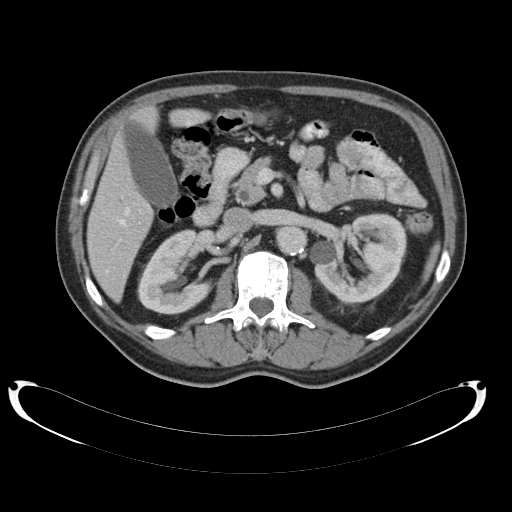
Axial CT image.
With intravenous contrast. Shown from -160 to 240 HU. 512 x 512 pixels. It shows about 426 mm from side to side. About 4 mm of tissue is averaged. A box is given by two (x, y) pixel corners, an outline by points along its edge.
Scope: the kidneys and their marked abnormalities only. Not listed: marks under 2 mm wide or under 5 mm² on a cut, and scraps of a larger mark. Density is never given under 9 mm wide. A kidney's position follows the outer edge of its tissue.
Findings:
Right kidney tissue: (137, 228)-(213, 317), cut through its middle third. Left kidney tissue: outline (374, 214) (384, 214) (390, 216) (401, 225) (405, 235) (405, 249) (403, 258) (392, 282) (380, 294) (372, 299) (362, 302) (350, 303) (343, 301) (333, 294) (318, 278) (315, 265) (328, 265) (335, 261) (336, 268) (348, 282) (355, 283) (361, 280) (369, 270) (369, 261) (365, 246) (367, 243) (373, 243) (378, 241) (380, 238) (380, 234) (377, 231) (366, 231) (358, 233) (354, 228) (354, 220) (360, 216).
2.5 x 2.2 cm focal abnormality of the left kidney, medial part, at (307, 239)-(338, 266); average density 15 HU, close to water in density, lower than the kidney tissue beside it (about 105 HU).
No focal abnormality is recorded in the right kidney on this cut.